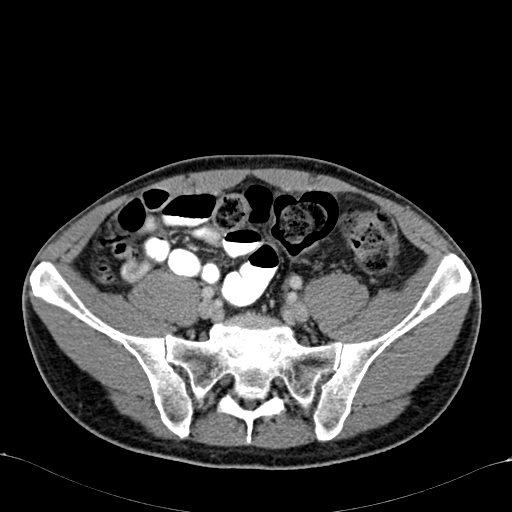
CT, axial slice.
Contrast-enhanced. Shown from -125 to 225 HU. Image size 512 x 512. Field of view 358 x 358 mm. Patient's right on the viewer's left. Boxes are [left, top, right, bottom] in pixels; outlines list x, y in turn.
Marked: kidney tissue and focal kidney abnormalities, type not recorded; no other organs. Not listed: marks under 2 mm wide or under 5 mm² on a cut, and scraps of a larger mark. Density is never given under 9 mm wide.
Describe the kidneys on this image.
The slice lies below the level of the kidney, by roughly 7 cm; no kidney tissue is cut.